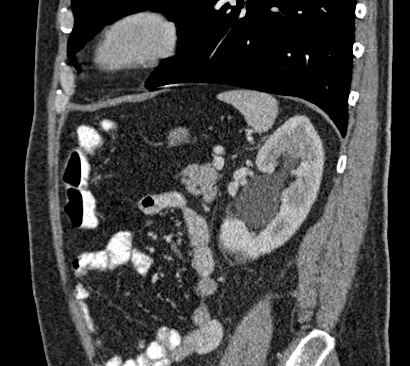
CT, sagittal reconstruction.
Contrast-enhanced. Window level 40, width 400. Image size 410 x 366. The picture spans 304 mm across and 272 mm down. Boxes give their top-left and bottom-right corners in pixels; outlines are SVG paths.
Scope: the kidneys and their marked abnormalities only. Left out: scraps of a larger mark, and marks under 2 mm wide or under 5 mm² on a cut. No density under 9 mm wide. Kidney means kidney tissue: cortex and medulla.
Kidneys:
Left kidney tissue: outline M296 115H304L311 121L323 145V174L316 197L307 217L288 241L282 246L254 260H240L234 254L228 253L220 244L219 234L223 220L226 218H233L238 220L244 224L254 235H257L280 211L282 193L296 179L295 172L300 164V161L295 156L282 155L277 162V166L272 172L268 174L260 171L258 168L257 156L266 140L272 134L275 133L278 128L286 121Z.
No lesion is recorded in the left kidney on this cut.